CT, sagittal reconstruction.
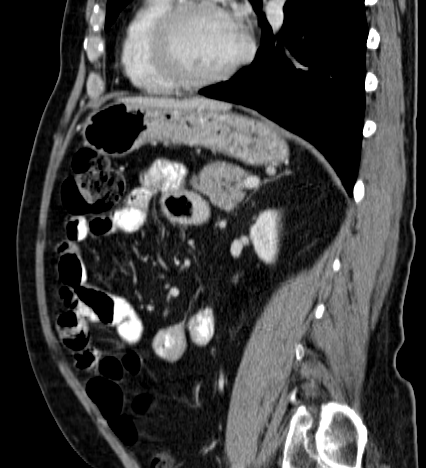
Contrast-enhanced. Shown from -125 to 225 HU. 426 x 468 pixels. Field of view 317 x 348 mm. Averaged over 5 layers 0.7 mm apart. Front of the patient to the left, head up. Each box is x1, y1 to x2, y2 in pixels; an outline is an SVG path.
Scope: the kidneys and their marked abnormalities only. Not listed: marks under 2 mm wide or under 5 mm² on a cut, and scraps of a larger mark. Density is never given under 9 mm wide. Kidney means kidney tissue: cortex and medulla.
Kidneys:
Left kidney tissue: x1=248 y1=208 x2=281 y2=264.
No focal lesion is recorded in the left kidney on this cut.